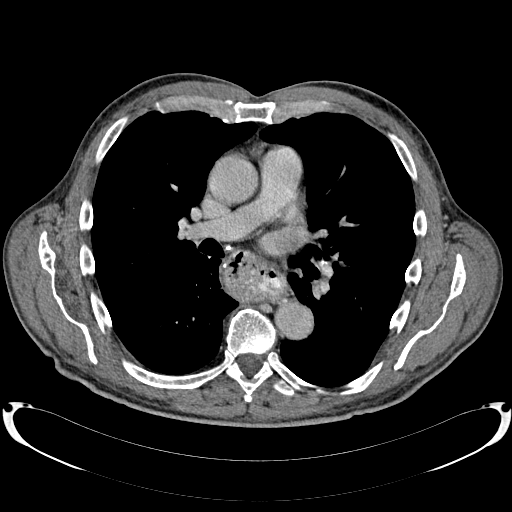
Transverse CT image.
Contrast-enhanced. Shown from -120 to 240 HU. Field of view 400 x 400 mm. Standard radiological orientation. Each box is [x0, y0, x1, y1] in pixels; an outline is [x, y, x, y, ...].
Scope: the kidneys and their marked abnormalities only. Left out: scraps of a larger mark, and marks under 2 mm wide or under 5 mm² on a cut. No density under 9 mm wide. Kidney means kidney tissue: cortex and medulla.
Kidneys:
This slice is about 9 cm above the level of the kidneys and shows no kidney.